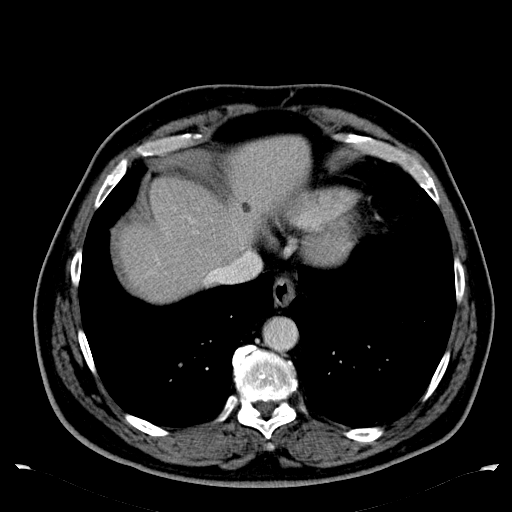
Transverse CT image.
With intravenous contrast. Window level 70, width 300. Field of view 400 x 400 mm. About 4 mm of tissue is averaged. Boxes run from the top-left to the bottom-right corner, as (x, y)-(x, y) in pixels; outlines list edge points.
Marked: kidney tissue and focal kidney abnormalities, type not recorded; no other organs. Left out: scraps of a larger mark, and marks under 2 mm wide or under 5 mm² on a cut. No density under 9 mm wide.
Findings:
No kidney is on this slice, which lies about 5 cm above the level of the kidneys.